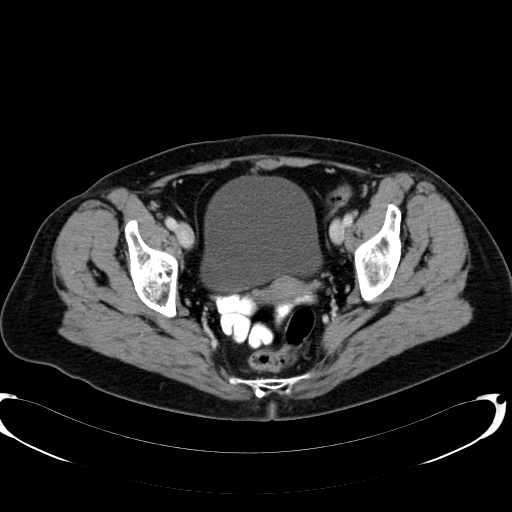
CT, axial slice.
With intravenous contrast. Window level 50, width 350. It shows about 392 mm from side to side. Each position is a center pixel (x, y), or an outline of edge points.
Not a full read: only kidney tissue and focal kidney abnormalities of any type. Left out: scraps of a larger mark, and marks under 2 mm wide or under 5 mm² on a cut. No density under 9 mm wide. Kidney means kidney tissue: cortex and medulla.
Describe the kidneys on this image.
This slice is about 13 cm below the level of the kidneys and shows no kidney.